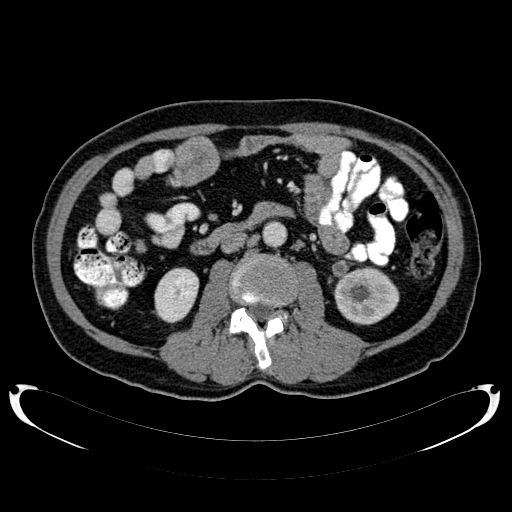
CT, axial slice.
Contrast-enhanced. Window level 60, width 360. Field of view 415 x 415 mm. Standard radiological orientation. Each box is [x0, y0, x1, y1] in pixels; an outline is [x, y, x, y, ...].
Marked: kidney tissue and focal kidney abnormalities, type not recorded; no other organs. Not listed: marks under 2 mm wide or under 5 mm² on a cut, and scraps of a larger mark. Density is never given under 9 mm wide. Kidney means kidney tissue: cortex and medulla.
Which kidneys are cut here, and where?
The right renal parenchyma is at [153, 267, 201, 324]; the slice crosses its lower pole. The left renal parenchyma is at [332, 266, 402, 326]; the slice crosses its lower pole.
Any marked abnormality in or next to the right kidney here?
No. The right kidney shows no marked lesion here.
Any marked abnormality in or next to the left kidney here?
No. No lesion is recorded in the left kidney on this cut.